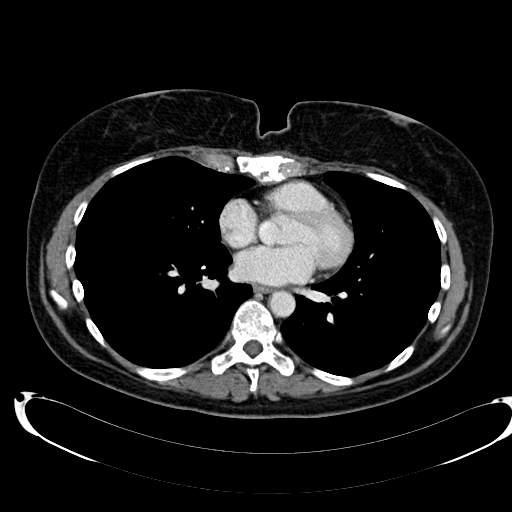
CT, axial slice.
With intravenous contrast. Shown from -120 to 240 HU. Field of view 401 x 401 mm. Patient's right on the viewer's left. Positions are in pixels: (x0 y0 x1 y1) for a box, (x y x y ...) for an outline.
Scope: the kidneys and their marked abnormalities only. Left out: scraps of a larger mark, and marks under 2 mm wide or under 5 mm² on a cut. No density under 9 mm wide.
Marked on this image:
No kidney is on this slice, which lies about 12 cm above the level of the kidneys.